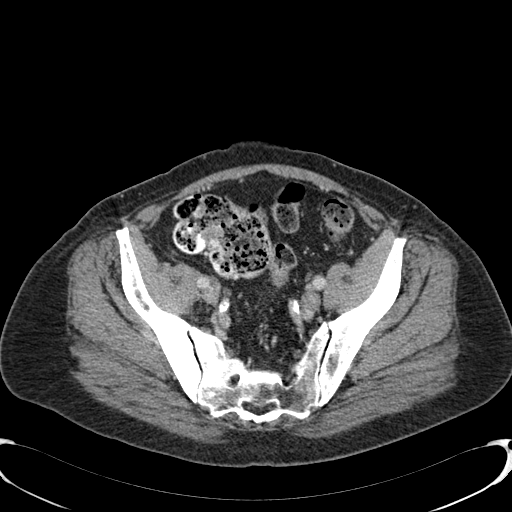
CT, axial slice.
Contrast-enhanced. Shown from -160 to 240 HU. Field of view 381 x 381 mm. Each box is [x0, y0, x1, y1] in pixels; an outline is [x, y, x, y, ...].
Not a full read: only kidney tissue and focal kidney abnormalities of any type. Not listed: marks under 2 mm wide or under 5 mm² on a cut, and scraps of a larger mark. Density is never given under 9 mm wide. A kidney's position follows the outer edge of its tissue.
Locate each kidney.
This slice is about 11 cm below the level of the kidneys and shows no kidney.
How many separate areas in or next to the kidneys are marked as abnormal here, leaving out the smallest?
None.